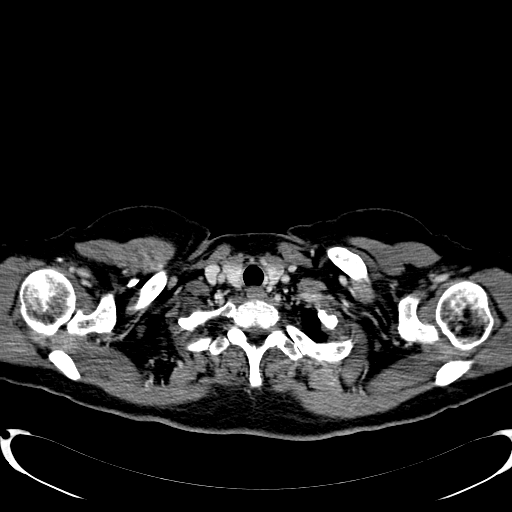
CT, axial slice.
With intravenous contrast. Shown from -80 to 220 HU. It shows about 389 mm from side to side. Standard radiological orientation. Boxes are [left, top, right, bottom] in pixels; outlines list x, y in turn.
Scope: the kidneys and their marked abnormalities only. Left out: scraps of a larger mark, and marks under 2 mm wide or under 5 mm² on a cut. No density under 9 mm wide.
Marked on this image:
The slice lies above the level of the kidneys, by roughly 25 cm; no kidney tissue is cut.